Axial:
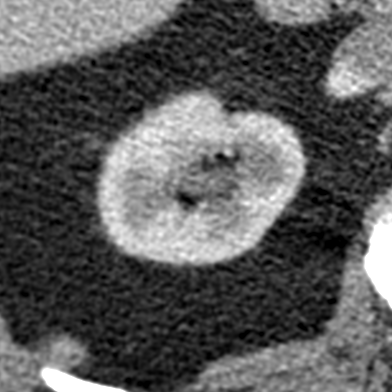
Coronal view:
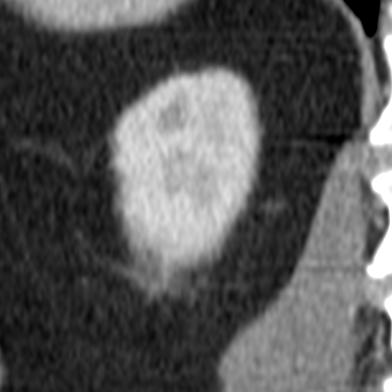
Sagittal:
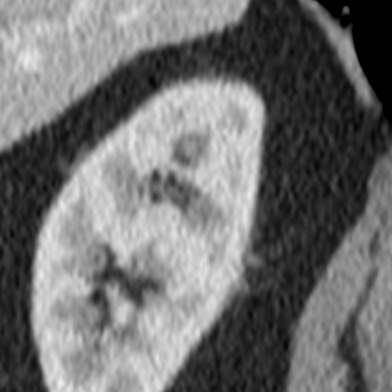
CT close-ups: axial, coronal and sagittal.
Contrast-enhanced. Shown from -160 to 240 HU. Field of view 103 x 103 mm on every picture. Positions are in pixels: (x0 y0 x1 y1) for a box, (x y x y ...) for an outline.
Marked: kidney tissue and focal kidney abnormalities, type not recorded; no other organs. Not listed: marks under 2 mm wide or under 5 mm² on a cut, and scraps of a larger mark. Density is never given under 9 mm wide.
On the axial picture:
Right kidney tissue: (93 86 307 270); the slice crosses its upper third.
No lesion is recorded in the right kidney on this cut.
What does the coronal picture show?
The right renal parenchyma is at (112 68 261 276).
No focal abnormality is marked in the right kidney on this image.
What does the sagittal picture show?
Right kidney tissue: (28 74 269 391).
No focal abnormality is marked in the right kidney on this image.